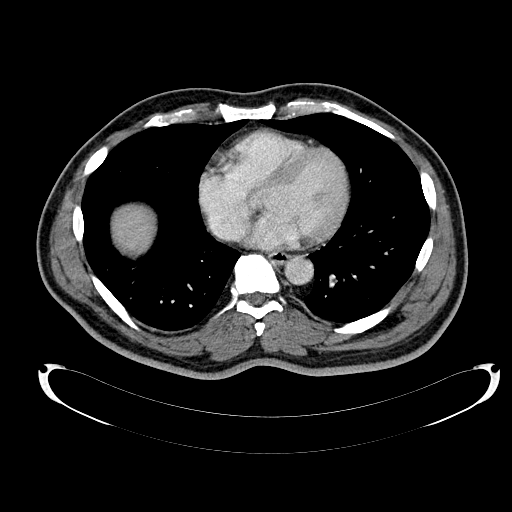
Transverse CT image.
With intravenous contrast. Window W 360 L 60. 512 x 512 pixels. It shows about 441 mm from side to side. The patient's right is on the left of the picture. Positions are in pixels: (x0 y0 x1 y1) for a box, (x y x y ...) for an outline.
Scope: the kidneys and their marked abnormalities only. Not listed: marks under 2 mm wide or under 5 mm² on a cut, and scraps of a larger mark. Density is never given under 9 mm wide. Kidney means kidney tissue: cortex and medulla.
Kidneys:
The slice lies above the level of the kidneys, by roughly 8 cm; no kidney tissue is cut.